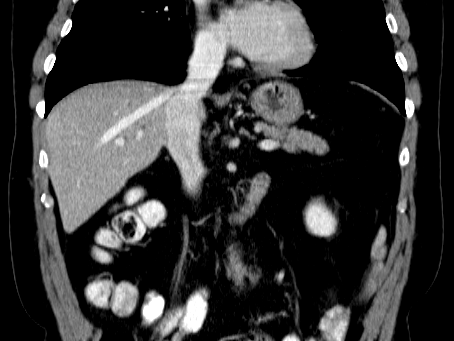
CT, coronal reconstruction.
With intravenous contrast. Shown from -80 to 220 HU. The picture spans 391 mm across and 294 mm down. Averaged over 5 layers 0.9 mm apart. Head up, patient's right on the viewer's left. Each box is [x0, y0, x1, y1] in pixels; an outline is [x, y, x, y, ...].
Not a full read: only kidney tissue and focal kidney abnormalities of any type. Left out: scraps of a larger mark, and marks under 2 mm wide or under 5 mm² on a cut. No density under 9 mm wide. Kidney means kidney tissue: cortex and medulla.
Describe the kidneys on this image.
The right kidney is not seen on this cut. The left renal parenchyma is at [303, 200, 337, 239].
Focal abnormality of the left kidney, at [319, 196, 324, 203]; seen only at its margin on this cut.